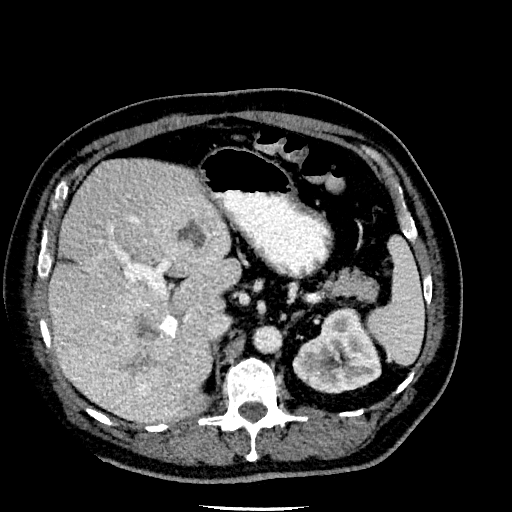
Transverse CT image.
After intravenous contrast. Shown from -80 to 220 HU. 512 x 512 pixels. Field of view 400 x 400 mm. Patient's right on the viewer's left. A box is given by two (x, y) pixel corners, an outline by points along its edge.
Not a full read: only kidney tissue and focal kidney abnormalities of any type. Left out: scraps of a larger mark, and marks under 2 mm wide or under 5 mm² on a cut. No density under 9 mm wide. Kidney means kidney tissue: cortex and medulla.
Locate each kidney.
The right renal fossa holds no kidney. The left renal parenchyma is at (291, 308)-(382, 395), cut through its upper third.
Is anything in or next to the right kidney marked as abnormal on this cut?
No.
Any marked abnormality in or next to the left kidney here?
No. The left kidney shows no marked focal abnormality here.